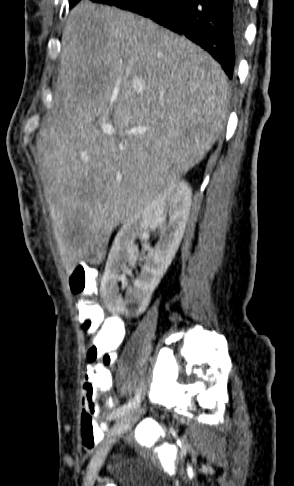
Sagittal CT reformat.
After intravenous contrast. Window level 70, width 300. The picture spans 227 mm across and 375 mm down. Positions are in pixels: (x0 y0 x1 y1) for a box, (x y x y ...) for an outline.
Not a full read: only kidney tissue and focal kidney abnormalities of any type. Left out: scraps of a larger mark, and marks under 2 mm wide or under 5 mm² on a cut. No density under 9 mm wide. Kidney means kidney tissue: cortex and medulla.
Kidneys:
Right kidney (98 179 194 319).
[{"finding": "lesion", "kidney": "right", "site": "lower pole", "size": "9 x 8 mm", "location": "(126 302 139 314)"}]